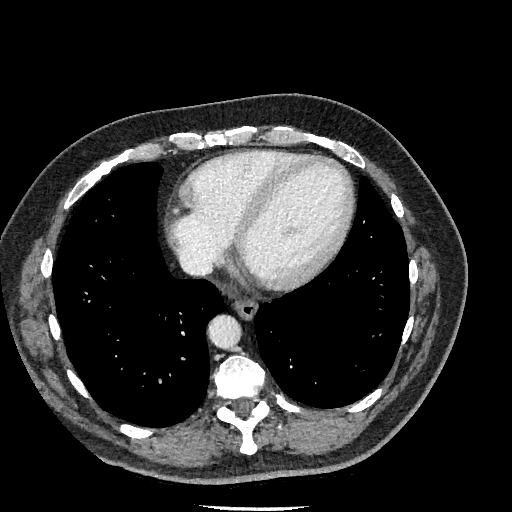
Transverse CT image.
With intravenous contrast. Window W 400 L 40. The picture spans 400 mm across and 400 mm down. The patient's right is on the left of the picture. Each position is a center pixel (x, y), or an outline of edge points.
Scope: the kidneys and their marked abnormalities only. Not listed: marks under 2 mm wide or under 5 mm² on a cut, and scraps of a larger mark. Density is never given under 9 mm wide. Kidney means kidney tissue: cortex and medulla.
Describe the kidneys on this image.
No kidney is on this slice, which lies roughly 5 cm above the level of the kidney.